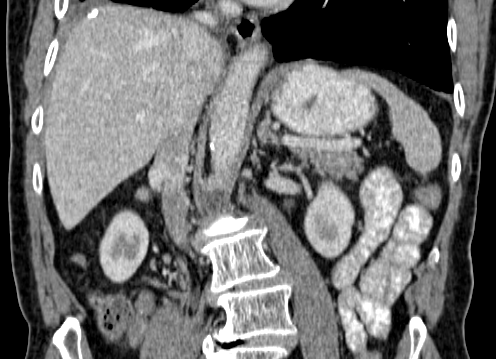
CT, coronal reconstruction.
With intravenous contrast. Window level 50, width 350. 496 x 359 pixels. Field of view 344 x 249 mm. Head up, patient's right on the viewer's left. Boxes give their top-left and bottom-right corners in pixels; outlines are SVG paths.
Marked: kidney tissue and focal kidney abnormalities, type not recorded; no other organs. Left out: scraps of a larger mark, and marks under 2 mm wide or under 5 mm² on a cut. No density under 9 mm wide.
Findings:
The right renal parenchyma is at x1=97 y1=212 x2=150 y2=283. Left kidney tissue: x1=302 y1=186 x2=356 y2=259.
No focal abnormality is marked in either kidney on this image.